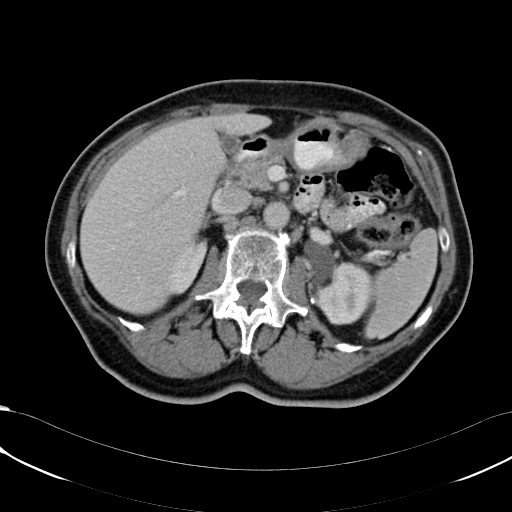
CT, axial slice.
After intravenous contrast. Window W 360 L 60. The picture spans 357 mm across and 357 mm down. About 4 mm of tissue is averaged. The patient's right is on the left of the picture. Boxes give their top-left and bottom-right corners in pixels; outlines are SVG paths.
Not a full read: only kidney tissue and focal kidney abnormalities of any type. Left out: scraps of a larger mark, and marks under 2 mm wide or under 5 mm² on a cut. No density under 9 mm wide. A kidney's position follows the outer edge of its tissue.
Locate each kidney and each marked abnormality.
The right renal parenchyma is at x1=164 y1=238 x2=209 y2=296, cut through its upper pole. The left renal parenchyma is at x1=314 y1=262 x2=373 y2=326; the slice crosses its upper pole.
No focal abnormality is marked in either kidney on this image.